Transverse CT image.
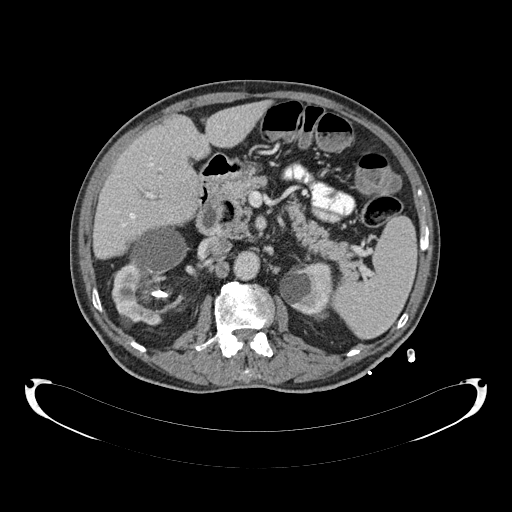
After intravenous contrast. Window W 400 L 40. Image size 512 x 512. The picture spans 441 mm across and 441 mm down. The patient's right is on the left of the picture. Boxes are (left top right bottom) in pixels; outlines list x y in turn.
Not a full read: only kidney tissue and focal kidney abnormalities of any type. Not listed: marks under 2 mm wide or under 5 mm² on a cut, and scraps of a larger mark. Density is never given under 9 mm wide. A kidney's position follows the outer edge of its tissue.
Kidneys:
Right kidney tissue: in two parts, outline (130 262 137 267 141 277 144 279 141 284 141 288 136 293 129 287 125 287 121 290 121 294 136 294 136 300 142 307 152 312 155 312 161 316 162 321 156 326 148 325 144 322 133 321 129 317 121 314 114 300 112 299 115 274 117 276) and (147 268 169 280). Left kidney tissue: outline (317 261 322 261 329 265 332 271 331 299 328 308 321 313 325 317 309 316 302 314 292 309 286 303 297 303 311 291 311 280 309 277 303 273 291 271 302 264), cut through its upper third.
Abnormality of the right kidney, posterior part, 15 mm, at (117 314 134 332); about -10 HU inside, darker than the nearby kidney tissue (about 115 HU).
Right renal abnormality, at (120 286 135 296); only its edge is cut here.
The right kidney has an abnormality of 51 mm, outline (163 225 168 225 184 238 186 241 185 257 179 264 163 272 150 270 150 276 143 279 141 278 137 268 131 263 129 259 129 253 133 248 135 240 139 238 147 228 158 229); about 15 HU inside, near water density, darker than the nearby kidney tissue (about 85 HU).
The right kidney has an abnormality of 5 mm, posterior part, at (138 310 145 318).
The left kidney has an abnormality of 29 mm, medial part, at (279 270 312 305); about 0 HU inside, close to water in density, lower than the kidney tissue beside it (about 90 HU).